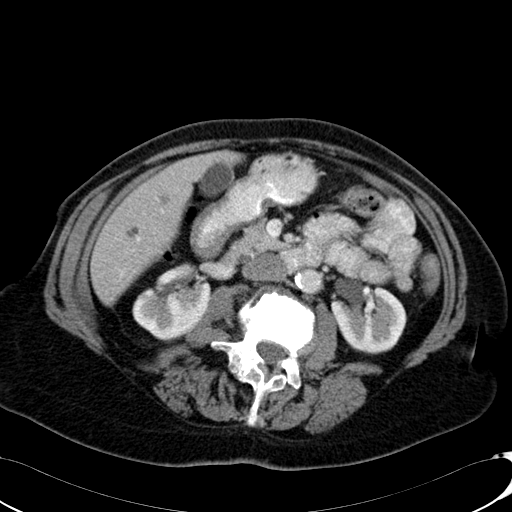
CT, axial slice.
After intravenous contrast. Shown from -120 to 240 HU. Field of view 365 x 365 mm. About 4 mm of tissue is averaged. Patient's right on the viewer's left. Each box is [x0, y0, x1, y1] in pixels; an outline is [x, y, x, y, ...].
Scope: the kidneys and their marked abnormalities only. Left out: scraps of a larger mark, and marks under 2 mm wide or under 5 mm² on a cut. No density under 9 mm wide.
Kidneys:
The right renal parenchyma is at [131, 281, 211, 341], at the level of its interpolar region. Left kidney tissue: [330, 286, 408, 355].
Right renal abnormality, at [138, 292, 147, 299]; under 5 mm on this cut.
The left kidney shows no marked abnormality here.